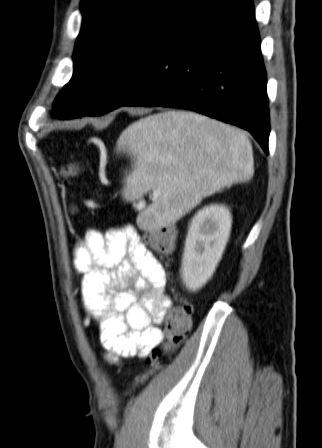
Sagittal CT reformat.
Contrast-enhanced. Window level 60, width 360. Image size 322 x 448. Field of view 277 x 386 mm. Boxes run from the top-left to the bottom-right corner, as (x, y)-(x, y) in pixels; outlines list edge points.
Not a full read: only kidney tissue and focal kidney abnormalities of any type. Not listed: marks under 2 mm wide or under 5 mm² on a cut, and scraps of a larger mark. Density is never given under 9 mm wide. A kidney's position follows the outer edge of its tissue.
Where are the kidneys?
Left kidney tissue: (179, 202)-(234, 293).
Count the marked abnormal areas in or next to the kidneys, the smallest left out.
None.
No focal abnormality is recorded in the left kidney on this cut.